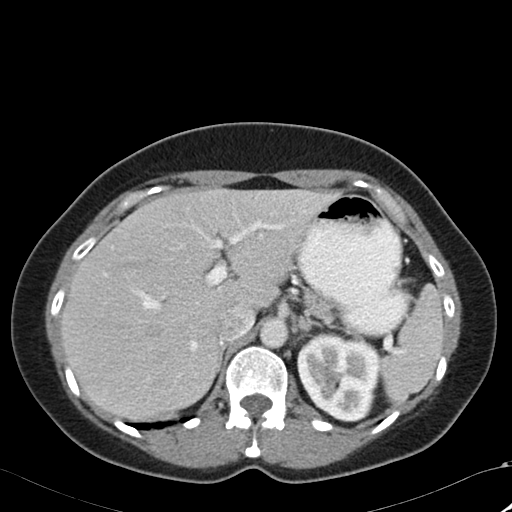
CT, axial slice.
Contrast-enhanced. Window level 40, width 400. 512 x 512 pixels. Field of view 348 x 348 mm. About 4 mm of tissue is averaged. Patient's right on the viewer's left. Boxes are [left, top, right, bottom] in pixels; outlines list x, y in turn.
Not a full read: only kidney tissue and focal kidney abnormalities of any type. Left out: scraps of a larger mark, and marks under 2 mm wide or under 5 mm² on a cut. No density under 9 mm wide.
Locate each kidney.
The right kidney is not seen on this cut. Left kidney tissue: outline [323, 334, 334, 334, 344, 338, 341, 338, 341, 340, 363, 341, 373, 347, 378, 357, 378, 379, 376, 386, 372, 390, 372, 403, 370, 411, 364, 419, 360, 419, 359, 421, 343, 421, 330, 415, 322, 410, 312, 400, 306, 387, 304, 385, 303, 386, 303, 382, 301, 381, 298, 372, 299, 353, 301, 349, 309, 341], at the level of its upper pole.
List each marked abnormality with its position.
No abnormality is recorded in the left kidney on this cut.